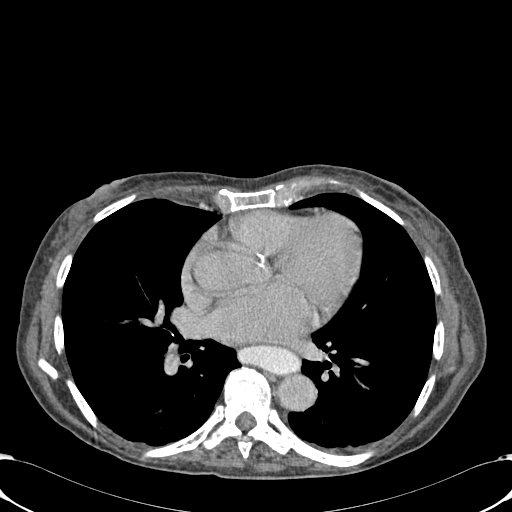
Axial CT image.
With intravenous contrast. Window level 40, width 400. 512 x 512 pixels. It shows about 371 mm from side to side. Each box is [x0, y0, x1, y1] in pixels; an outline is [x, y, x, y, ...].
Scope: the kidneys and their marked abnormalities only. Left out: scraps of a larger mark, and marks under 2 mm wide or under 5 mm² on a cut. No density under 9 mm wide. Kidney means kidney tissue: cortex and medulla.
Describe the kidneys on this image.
The slice lies above the level of the kidneys, by about 15 cm; no kidney tissue is cut.